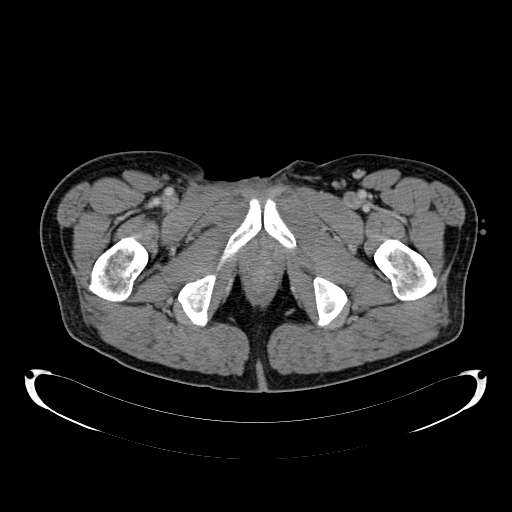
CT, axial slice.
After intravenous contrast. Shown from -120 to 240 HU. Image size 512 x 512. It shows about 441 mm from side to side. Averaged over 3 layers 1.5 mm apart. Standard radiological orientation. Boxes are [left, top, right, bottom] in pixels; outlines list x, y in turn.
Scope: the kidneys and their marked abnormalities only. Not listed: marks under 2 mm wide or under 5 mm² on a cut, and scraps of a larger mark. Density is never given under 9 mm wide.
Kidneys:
The slice lies below the level of the kidneys, by about 19 cm; no kidney tissue is cut.